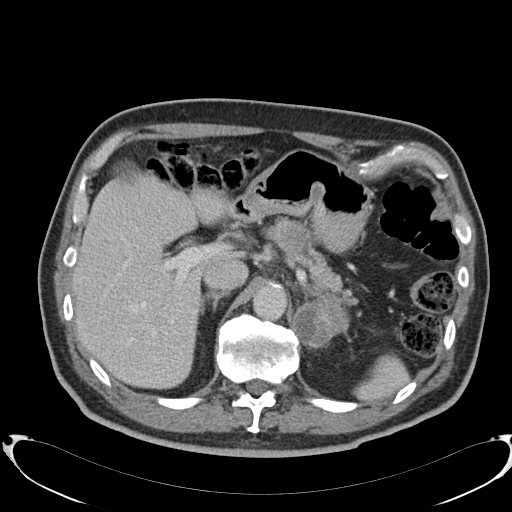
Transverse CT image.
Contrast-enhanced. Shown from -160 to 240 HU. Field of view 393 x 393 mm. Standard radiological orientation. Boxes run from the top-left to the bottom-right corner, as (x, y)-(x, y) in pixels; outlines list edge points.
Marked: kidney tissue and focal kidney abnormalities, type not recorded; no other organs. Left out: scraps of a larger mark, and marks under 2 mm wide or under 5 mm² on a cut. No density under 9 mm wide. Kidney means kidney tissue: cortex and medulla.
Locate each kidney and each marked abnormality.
No kidney is on this slice, which lies less than 3 cm above the level of the kidneys.